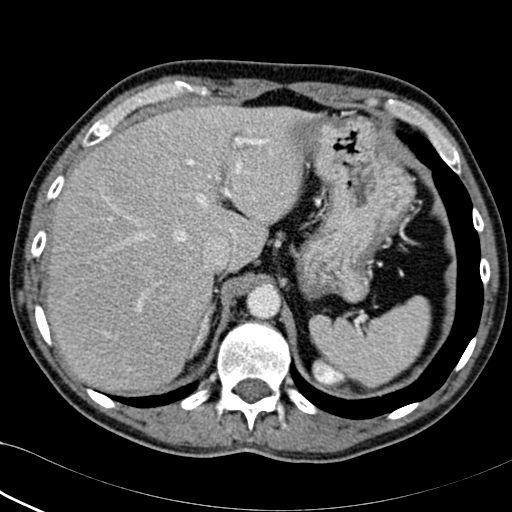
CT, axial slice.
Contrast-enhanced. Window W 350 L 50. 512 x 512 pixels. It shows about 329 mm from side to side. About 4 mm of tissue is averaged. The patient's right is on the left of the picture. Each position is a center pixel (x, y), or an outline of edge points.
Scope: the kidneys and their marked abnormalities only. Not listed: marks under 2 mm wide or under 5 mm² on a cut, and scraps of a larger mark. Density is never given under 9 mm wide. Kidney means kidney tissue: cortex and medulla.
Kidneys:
The slice lies above the level of the kidney, by less than 3 cm; no kidney tissue is cut.